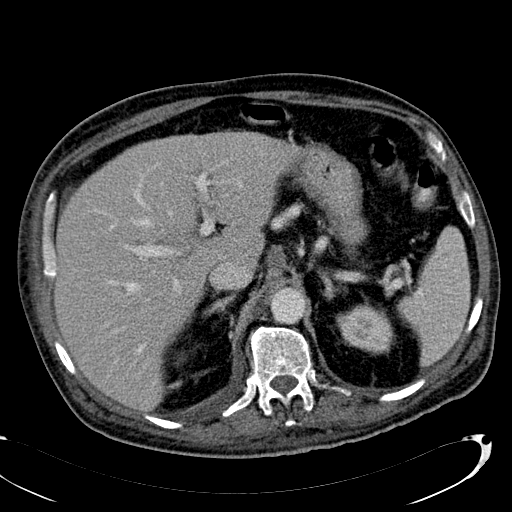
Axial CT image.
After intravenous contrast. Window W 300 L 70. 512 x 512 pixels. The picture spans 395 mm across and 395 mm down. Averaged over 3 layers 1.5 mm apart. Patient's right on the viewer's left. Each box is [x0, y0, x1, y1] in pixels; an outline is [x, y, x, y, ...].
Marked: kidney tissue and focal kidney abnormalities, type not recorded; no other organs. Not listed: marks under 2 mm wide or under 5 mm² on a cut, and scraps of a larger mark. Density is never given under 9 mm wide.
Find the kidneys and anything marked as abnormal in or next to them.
The right kidney ends at about this level. Left kidney tissue: outline [363, 305, 384, 312, 386, 317, 389, 319, 391, 327, 393, 328, 393, 340, 391, 341, 390, 350, 388, 353, 373, 354, 370, 351, 358, 349, 357, 347, 351, 346, 348, 342, 343, 340, 340, 329, 337, 325, 337, 315, 344, 314, 345, 312, 352, 310, 354, 307], at the level of its upper third.
No abnormality is recorded in the left kidney on this cut.